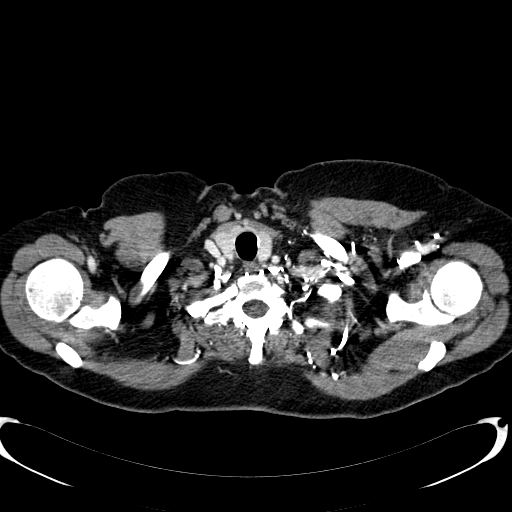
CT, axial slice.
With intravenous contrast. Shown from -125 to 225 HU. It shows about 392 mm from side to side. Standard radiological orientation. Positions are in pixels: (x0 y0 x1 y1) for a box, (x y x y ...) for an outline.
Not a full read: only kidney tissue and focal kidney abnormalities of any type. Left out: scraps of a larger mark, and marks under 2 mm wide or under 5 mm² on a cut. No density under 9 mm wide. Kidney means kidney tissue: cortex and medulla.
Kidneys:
The slice lies above the level of the kidneys, by about 28 cm; no kidney tissue is cut.